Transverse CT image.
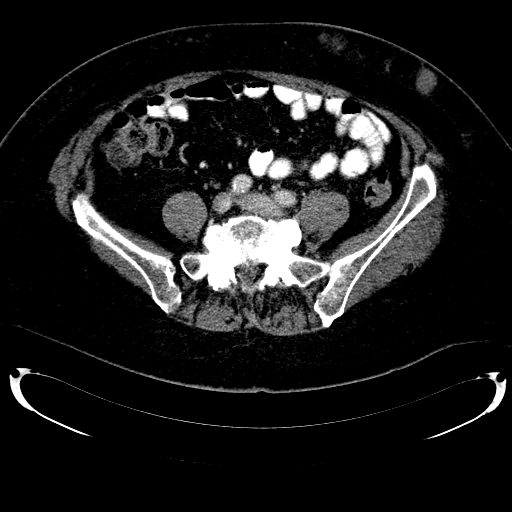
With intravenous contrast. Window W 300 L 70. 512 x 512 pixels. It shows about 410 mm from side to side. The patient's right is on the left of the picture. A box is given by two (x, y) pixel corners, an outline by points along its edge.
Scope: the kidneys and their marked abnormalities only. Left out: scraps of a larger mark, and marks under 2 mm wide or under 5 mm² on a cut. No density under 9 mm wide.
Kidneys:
No kidney is on this slice, which lies about 3 cm below the level of the kidney.